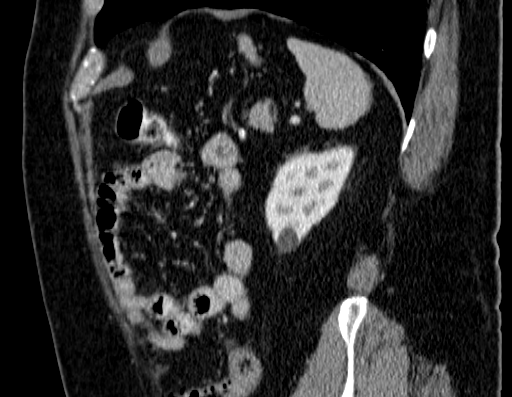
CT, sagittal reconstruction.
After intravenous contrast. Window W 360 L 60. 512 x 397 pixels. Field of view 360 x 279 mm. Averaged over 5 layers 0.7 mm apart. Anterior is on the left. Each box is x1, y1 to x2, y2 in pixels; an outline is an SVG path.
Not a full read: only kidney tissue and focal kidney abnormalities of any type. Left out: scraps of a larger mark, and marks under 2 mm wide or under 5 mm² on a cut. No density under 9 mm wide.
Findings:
Left kidney tissue: outline M339 146L351 148L354 152V157L350 172L335 205L320 222L315 224L311 228L308 234L301 242L298 241L295 230L291 226H287L281 232L278 240L275 241L273 233L267 224L266 202L279 169L287 160L291 159L294 156L303 153H319L323 151H328Z.
The left kidney has an abnormality of 20 mm, lower third, outline M286 226H292L295 229L297 233L299 245L290 252H284L283 253L279 252L278 247L276 245V241L283 228Z; about 10 HU inside, close to water in density.